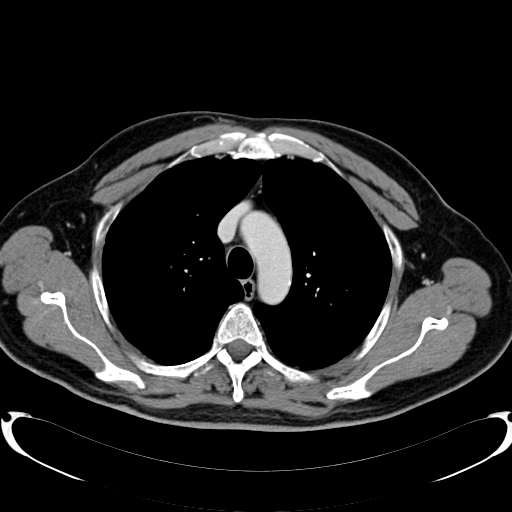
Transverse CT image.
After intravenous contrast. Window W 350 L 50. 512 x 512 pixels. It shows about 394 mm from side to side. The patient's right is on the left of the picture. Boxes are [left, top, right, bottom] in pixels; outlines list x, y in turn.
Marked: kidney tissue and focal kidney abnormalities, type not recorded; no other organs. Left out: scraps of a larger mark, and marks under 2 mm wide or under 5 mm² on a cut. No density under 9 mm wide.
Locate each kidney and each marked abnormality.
No kidney is on this slice, which lies roughly 19 cm above the level of the kidneys.